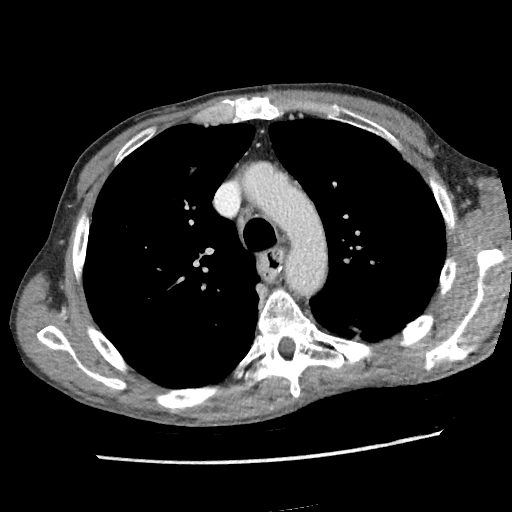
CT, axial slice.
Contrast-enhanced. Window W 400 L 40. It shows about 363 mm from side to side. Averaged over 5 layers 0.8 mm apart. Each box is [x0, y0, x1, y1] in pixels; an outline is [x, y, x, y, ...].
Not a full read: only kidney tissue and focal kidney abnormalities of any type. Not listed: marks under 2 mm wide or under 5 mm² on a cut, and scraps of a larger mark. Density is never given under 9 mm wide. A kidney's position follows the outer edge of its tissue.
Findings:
The slice lies above the level of the kidneys, by roughly 15 cm; no kidney tissue is cut.